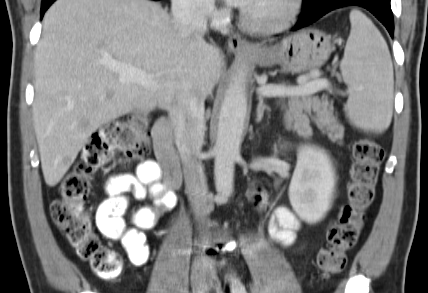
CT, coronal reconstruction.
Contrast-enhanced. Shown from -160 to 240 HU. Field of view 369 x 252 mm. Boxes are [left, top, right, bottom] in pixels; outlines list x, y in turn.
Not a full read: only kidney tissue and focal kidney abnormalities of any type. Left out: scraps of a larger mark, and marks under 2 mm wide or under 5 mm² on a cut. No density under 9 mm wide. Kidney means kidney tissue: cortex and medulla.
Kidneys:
The right kidney is not seen on this cut. Left kidney [287, 144, 337, 226].
The left kidney shows no marked lesion here.